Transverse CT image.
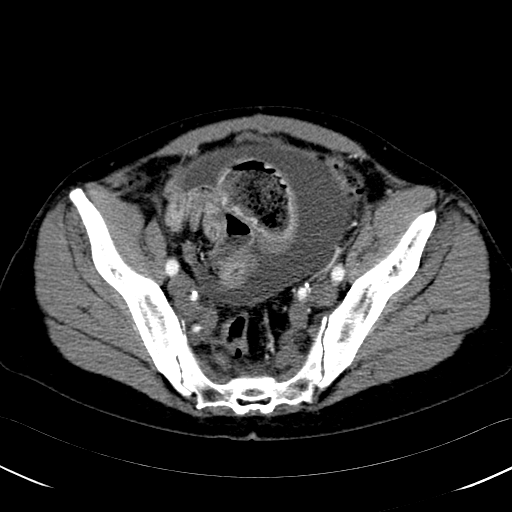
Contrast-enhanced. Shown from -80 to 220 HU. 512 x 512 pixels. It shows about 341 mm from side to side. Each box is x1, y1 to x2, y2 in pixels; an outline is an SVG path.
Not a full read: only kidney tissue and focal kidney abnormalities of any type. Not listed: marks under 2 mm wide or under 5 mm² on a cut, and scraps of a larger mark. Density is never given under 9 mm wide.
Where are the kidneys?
This slice is roughly 12 cm below the level of the kidneys and shows no kidney.
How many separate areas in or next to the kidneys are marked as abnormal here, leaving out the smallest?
None.